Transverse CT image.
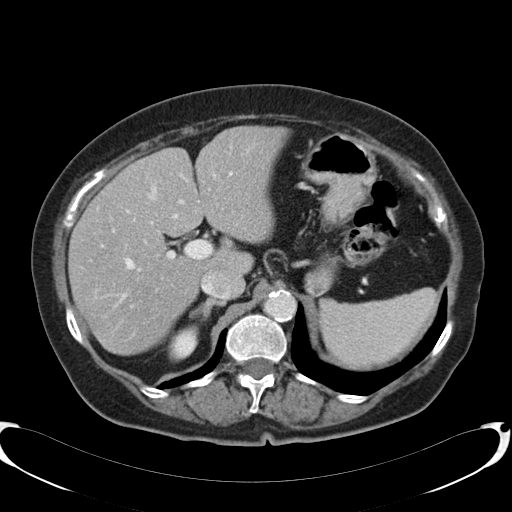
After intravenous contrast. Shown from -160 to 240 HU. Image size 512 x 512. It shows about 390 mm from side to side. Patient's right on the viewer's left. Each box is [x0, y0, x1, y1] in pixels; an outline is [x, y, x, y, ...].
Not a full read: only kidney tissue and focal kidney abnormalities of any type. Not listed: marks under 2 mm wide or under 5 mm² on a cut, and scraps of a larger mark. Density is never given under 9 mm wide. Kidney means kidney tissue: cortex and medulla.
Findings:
Right kidney tissue: outline [185, 330, 196, 330, 196, 347, 194, 348, 192, 353, 189, 354, 188, 356, 182, 358, 173, 358, 171, 356, 172, 340, 179, 333], cut through its upper pole. No left kidney on this image.
The right kidney shows no marked focal lesion here.